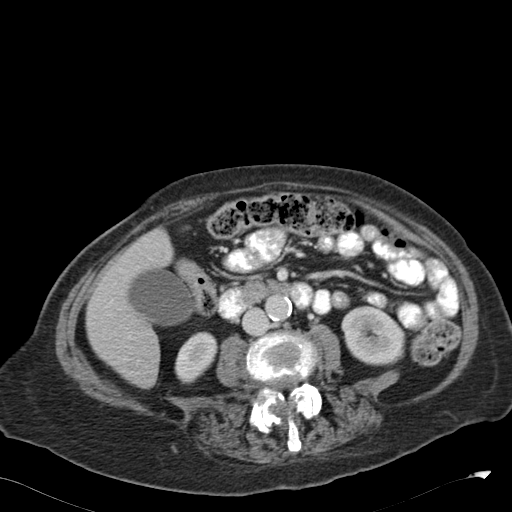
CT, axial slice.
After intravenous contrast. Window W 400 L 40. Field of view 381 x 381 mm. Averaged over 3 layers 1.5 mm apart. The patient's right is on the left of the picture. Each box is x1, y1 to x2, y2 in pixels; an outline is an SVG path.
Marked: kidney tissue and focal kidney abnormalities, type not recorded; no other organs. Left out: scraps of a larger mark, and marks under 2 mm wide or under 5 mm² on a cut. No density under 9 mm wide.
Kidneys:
Right kidney tissue: outline M198 333H208L213 336L217 344L216 356L211 365L198 378L194 381L184 382L178 377L176 373V361L181 347L190 337Z; the slice crosses its lower third. Left kidney tissue: outline M364 306L376 308L387 314L398 324L402 330L404 334L403 354L398 361L387 365H370L354 356L347 347L345 341V332L342 329V321L345 315L349 312Z, cut through its lower third.
No focal abnormality is marked in either kidney on this image.